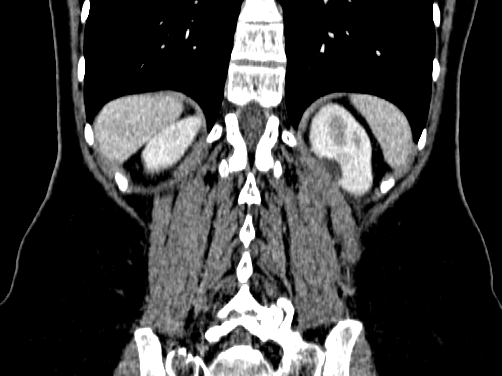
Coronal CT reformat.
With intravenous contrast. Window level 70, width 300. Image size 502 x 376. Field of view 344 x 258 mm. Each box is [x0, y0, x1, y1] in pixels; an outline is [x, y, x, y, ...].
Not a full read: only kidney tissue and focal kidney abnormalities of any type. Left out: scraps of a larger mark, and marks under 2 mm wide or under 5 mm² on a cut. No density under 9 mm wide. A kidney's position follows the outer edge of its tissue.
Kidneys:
Right kidney tissue: [142, 116, 203, 175]. Left kidney tissue: outline [323, 105, 341, 105, 344, 107, 362, 125, 369, 136, 371, 142, 371, 172, 373, 179, 369, 190, 363, 195, 355, 195, 353, 193, 349, 193, 342, 186, 340, 186, 337, 181, 342, 175, 342, 168, 340, 164, 336, 160, 327, 158, 325, 156, 319, 158, 312, 147, 310, 142, 310, 129, 312, 118, 314, 114].
The left kidney has a lesion of 19 mm, medial part, at [318, 154, 343, 180]; attenuation near 5 HU, lower than the kidney tissue beside it (about 170 HU).
The right kidney shows no marked lesion here.